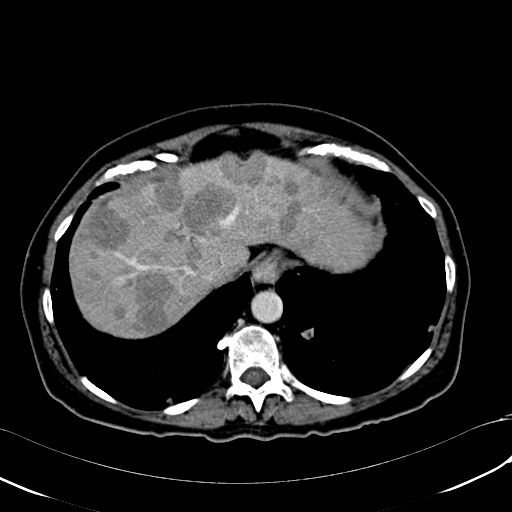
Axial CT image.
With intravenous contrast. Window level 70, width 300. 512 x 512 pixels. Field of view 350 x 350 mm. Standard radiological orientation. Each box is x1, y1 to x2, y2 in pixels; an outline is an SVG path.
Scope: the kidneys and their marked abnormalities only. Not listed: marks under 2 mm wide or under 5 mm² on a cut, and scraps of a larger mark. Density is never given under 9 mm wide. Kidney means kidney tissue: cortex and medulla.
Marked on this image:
The slice lies above the level of the kidneys, by about 4 cm; no kidney tissue is cut.